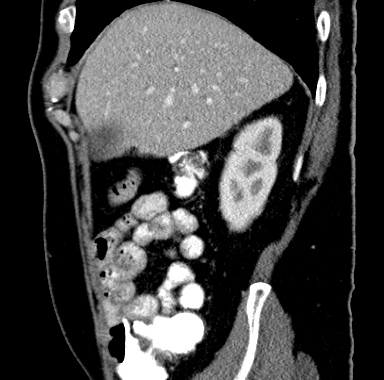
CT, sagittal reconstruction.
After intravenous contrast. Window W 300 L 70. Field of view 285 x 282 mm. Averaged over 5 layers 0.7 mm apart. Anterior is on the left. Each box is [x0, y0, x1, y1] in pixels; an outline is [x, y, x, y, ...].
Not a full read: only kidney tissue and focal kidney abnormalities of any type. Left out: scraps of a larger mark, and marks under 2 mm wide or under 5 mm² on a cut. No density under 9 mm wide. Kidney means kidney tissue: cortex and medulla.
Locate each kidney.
Right kidney tissue: outline [262, 119, 277, 120, 280, 123, 282, 129, 280, 153, 275, 163, 276, 174, 271, 189, 260, 211, 244, 229, 235, 230, 231, 228, 229, 221, 224, 216, 222, 208, 220, 185, 224, 178, 223, 172, 225, 167, 229, 163, 229, 159, 231, 157, 230, 155, 235, 151, 235, 142, 238, 139, 238, 137, 248, 127].
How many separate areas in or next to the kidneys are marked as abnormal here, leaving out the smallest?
None.
No focal abnormality is recorded in the right kidney on this cut.